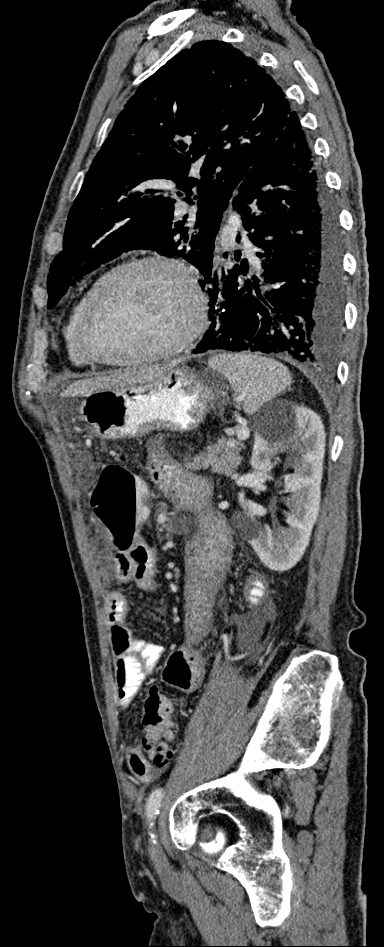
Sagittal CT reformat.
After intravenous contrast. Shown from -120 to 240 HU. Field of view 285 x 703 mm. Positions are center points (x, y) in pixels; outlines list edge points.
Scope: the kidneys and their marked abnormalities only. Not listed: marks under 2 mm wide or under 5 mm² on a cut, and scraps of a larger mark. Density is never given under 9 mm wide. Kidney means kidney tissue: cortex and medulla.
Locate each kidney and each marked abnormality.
Left kidney tissue: outline (291, 403) (306, 407) (315, 411) (318, 414) (326, 431) (326, 441) (322, 483) (320, 485) (319, 514) (312, 529) (308, 545) (299, 562) (287, 572) (278, 573) (265, 567) (251, 547) (250, 541) (258, 536) (257, 532) (259, 530) (259, 527) (258, 523) (252, 521) (246, 512) (248, 511) (250, 514) (259, 516) (260, 522) (264, 527) (272, 531) (285, 524) (285, 516) (289, 510) (287, 501) (291, 495) (291, 493) (285, 490) (285, 479) (293, 471) (293, 469) (291, 467) (292, 461) (298, 458) (303, 452) (298, 449) (287, 449) (284, 451) (279, 451) (273, 459) (279, 460) (278, 466) (272, 470) (269, 478) (266, 479) (264, 482) (258, 479) (258, 476) (251, 465) (250, 455) (252, 453) (253, 432) (264, 440) (269, 442) (276, 442) (281, 439) (288, 438) (294, 434) (296, 429) (297, 416).
- Abnormality of the left kidney, anterior lower pole, 25 x 17 mm, outline (238, 510) (246, 511) (246, 513) (252, 520) (258, 522) (259, 531) (257, 538) (251, 541) (243, 541) (240, 538) (239, 532) (232, 526) (231, 522) (232, 514) (235, 511); about 5 HU inside, near water density, lower than the kidney tissue beside it (about 65 HU).
- Abnormality of the left kidney, anterior upper pole, 35 x 31 mm, outline (272, 399) (286, 399) (294, 407) (297, 415) (295, 434) (289, 438) (277, 442) (268, 442) (262, 440) (254, 432) (252, 428) (252, 423) (255, 417) (254, 412) (265, 402); attenuation near 5 HU, close to water in density.